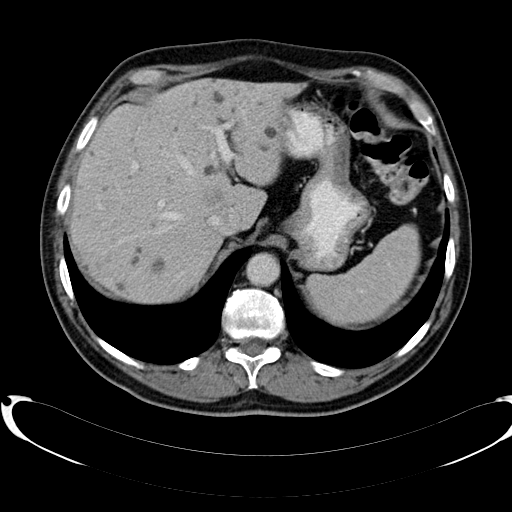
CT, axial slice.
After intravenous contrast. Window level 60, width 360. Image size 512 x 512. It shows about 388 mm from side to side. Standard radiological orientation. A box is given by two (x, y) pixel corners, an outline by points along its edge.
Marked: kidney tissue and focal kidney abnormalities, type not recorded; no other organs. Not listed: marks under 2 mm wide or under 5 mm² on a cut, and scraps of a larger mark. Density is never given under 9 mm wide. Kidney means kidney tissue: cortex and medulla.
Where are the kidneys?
The slice lies above the level of the kidneys, by roughly 4 cm; no kidney tissue is cut.
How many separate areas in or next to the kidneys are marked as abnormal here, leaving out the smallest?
None.